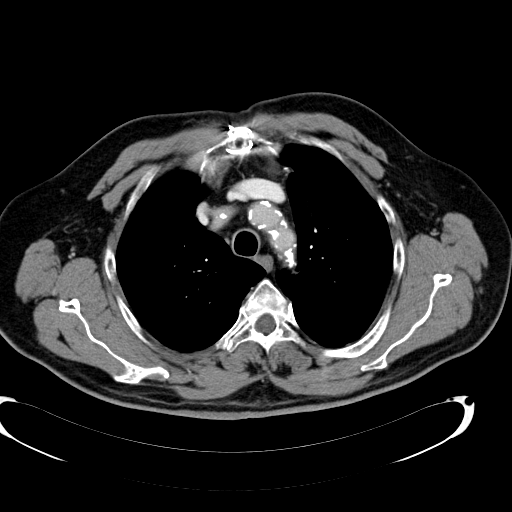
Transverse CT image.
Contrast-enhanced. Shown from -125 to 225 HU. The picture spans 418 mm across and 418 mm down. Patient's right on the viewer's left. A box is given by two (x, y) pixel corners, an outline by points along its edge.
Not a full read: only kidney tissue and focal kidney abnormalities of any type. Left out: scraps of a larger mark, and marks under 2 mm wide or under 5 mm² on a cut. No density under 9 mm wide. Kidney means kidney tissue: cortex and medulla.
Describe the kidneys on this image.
The slice lies above the level of the kidneys, by roughly 22 cm; no kidney tissue is cut.